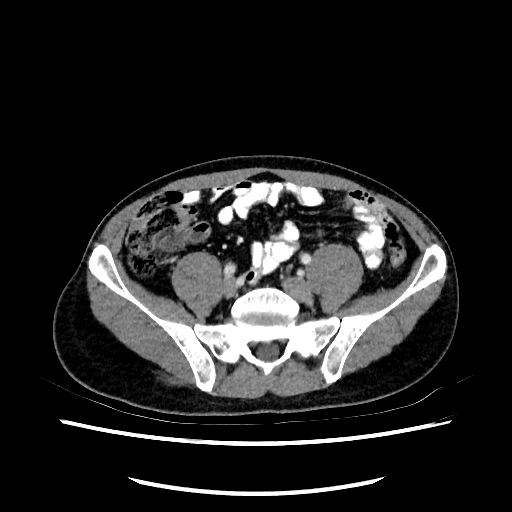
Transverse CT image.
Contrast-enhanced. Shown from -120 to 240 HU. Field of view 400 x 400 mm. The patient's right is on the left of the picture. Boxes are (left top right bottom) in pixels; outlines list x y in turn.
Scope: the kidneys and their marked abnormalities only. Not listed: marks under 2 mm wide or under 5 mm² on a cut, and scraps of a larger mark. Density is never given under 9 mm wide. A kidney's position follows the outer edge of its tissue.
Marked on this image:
No kidney is on this slice, which lies roughly 7 cm below the level of the kidneys.